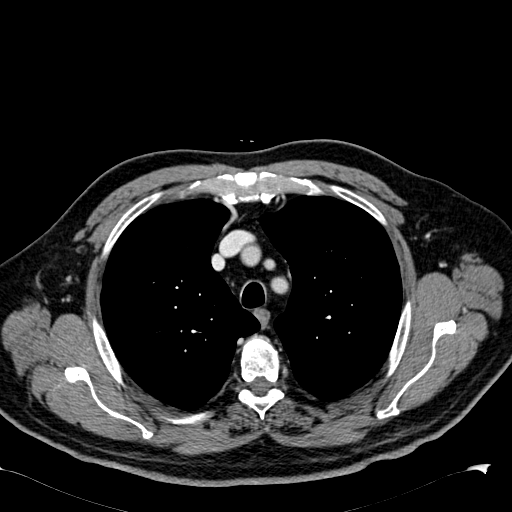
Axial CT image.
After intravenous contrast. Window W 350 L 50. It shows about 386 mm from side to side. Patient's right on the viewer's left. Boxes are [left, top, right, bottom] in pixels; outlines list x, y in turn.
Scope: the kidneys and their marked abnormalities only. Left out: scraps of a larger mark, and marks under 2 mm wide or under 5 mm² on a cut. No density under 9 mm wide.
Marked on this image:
The slice lies above the level of the kidney, by about 25 cm; no kidney tissue is cut.